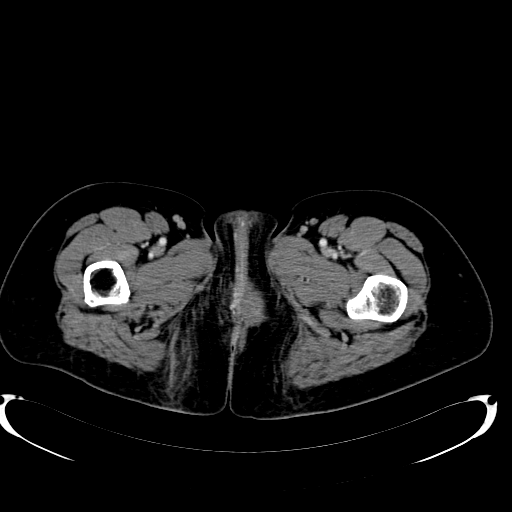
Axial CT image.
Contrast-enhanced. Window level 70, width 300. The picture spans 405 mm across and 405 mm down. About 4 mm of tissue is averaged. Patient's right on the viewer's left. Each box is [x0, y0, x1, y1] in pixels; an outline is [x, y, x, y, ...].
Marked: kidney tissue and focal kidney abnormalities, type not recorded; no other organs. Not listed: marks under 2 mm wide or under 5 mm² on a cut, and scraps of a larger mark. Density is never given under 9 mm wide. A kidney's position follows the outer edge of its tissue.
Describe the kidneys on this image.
No kidney is on this slice, which lies roughly 24 cm below the level of the kidney.